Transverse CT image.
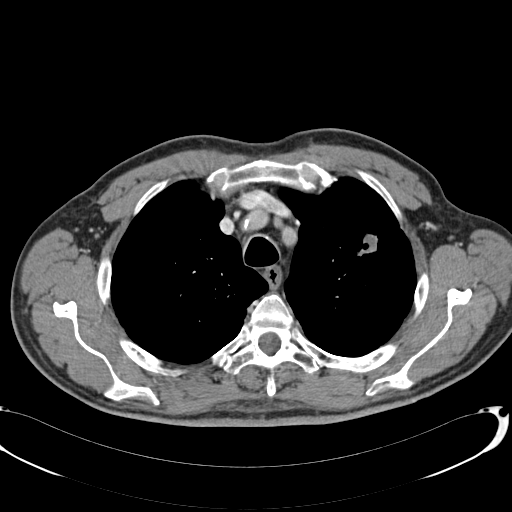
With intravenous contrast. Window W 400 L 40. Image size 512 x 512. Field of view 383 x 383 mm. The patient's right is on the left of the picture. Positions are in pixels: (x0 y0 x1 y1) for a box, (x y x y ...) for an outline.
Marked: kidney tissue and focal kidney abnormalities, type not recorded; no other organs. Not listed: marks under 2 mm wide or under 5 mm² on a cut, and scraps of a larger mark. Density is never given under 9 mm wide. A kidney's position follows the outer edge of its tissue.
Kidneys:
The slice lies above the level of the kidneys, by about 25 cm; no kidney tissue is cut.